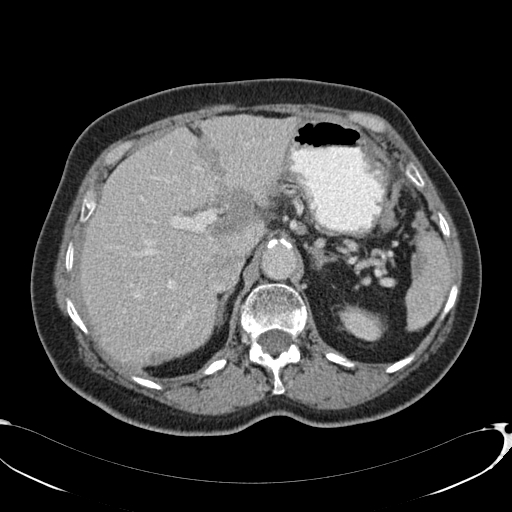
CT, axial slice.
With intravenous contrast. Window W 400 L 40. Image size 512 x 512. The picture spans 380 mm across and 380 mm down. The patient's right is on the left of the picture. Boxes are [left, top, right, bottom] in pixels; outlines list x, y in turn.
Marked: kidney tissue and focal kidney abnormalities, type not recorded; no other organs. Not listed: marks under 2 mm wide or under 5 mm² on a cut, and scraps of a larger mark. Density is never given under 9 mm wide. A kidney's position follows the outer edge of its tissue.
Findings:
The right kidney is not seen on this cut. The left renal parenchyma is at [341, 307, 382, 342], at the level of its upper pole.
No focal lesion is recorded in the left kidney on this cut.